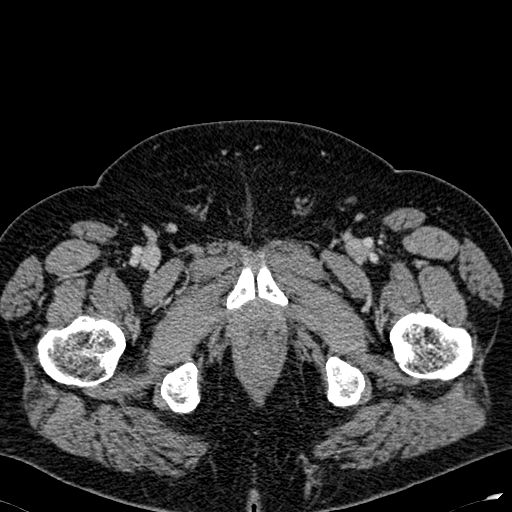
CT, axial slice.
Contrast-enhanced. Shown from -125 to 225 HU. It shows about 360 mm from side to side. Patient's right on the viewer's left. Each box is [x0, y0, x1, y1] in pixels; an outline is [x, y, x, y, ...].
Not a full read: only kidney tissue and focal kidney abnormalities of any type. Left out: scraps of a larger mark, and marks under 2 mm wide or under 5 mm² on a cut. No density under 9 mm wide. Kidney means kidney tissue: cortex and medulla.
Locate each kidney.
This slice is roughly 23 cm below the level of the kidneys and shows no kidney.
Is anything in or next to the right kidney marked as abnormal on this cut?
No.
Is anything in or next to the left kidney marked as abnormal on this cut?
No.